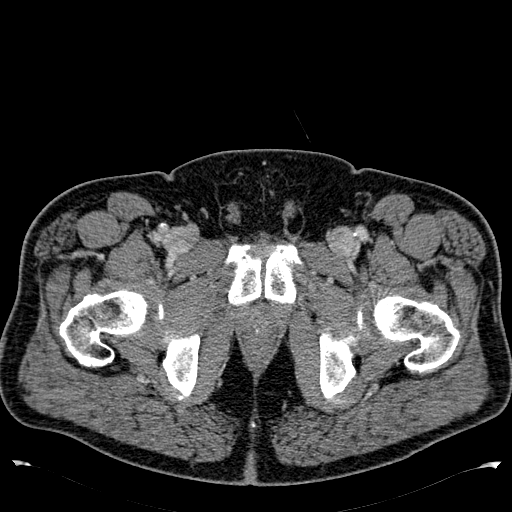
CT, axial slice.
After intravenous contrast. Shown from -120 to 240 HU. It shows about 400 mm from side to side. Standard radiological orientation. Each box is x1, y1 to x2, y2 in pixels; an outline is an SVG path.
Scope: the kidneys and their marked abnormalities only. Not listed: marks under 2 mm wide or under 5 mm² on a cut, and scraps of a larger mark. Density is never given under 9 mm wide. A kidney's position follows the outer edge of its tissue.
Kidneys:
This slice is roughly 20 cm below the level of the kidneys and shows no kidney.